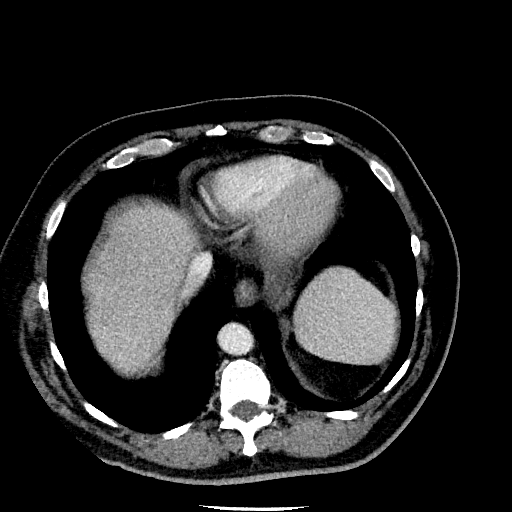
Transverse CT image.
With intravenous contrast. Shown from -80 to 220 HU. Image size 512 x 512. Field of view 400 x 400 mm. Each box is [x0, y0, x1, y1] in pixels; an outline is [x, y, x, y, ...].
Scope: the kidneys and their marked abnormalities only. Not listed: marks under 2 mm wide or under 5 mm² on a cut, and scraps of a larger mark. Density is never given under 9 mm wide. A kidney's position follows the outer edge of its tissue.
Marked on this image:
The slice lies above the level of the kidney, by roughly 3 cm; no kidney tissue is cut.